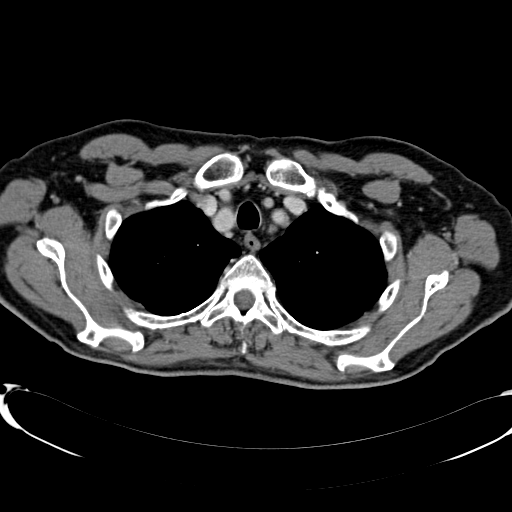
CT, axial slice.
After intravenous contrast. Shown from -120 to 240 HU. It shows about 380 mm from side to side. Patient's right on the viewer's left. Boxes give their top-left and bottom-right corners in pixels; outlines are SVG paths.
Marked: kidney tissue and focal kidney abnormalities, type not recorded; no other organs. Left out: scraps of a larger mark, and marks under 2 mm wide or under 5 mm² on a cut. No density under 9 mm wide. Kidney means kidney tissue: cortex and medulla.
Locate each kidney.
No kidney is on this slice, which lies about 28 cm above the level of the kidney.
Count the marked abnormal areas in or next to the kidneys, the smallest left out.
None.